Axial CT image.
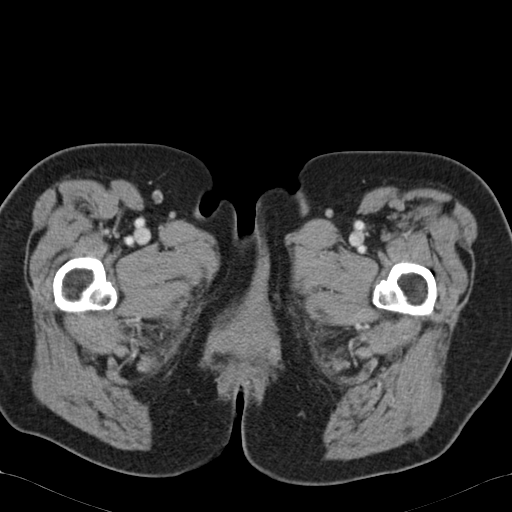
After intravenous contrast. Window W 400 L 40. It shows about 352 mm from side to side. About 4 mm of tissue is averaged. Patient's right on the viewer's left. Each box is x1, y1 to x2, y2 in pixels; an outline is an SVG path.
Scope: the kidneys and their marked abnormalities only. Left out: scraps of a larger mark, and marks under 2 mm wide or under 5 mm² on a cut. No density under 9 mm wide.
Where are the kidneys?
No kidney is on this slice, which lies about 23 cm below the level of the kidney.
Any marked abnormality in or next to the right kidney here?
No.
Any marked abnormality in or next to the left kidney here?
No.